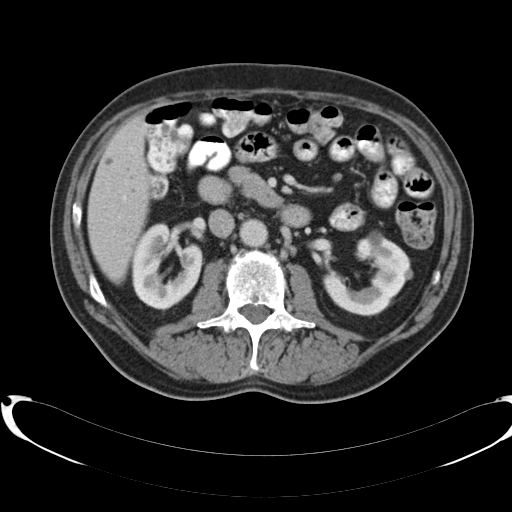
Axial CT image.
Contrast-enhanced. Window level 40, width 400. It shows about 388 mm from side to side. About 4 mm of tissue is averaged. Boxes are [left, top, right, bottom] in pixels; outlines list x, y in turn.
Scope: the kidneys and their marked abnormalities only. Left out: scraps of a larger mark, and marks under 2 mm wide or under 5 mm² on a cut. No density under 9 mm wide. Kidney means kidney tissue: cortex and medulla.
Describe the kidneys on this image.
The right renal parenchyma is at [131, 222, 205, 311]. Left kidney tissue: outline [368, 237, 369, 242, 374, 247, 376, 247, 380, 244, 382, 237, 396, 244, 407, 256, 410, 266, 410, 270, 408, 270, 404, 275, 406, 281, 401, 290, 395, 297, 392, 297, 389, 300, 389, 304, 384, 310, 380, 313, 372, 315, 353, 313, 340, 307, 331, 298, 325, 285, 326, 276, 336, 275, 342, 279, 348, 288, 355, 291, 367, 288, 370, 285, 370, 279, 376, 270, 377, 265, 372, 259, 362, 259, 358, 257, 356, 250, 356, 244], cut through its interpolar region.
The left kidney has a lesion of 12 mm, anterior part, at [368, 231, 383, 248]; mean about 25 HU, lower than the kidney tissue beside it (about 115 HU). The left kidney has a lesion of 8 mm, posterolateral part, at [387, 296, 395, 307]. 8 mm lesion of the left kidney, lateral part, at [403, 269, 414, 281].
No focal abnormality is marked in the right kidney on this image.
Summary: three marked lesions, the largest 12 mm on the left.